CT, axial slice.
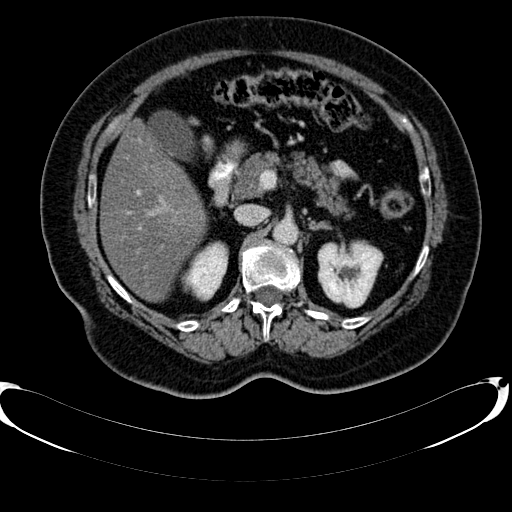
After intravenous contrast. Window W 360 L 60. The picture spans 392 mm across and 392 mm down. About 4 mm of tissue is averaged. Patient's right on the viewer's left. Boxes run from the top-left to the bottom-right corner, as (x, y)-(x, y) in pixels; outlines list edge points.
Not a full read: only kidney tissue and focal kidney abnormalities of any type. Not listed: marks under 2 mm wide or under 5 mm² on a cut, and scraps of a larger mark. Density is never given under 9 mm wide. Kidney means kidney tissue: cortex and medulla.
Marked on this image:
Right kidney tissue: outline (213, 243) (221, 243) (227, 248) (227, 269) (222, 278) (222, 282) (220, 280) (220, 281) (220, 287) (218, 285) (213, 294) (214, 296) (212, 296) (209, 300) (201, 300) (187, 286) (186, 278) (195, 258) (200, 252), at the level of its upper pole. Left kidney tissue: outline (357, 242) (364, 242) (375, 247) (383, 254) (383, 261) (382, 265) (377, 270) (374, 283) (367, 299) (363, 302) (364, 304) (357, 308) (350, 308) (342, 303) (336, 302) (331, 299) (325, 293) (324, 288) (319, 280) (319, 252) (325, 245) (335, 244) (337, 246) (336, 249) (340, 254) (347, 254) (351, 250) (350, 248) (352, 245).
No abnormality is recorded in either kidney on this cut.